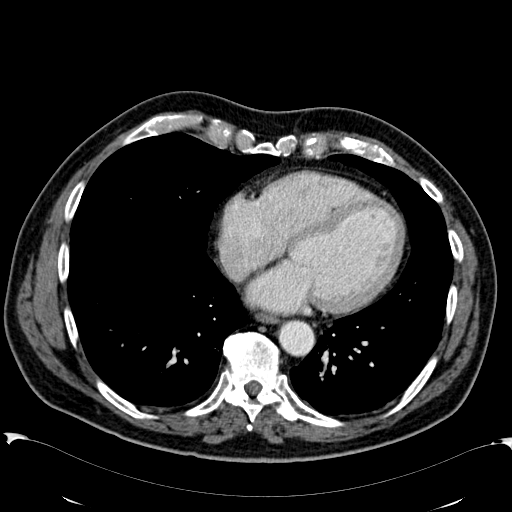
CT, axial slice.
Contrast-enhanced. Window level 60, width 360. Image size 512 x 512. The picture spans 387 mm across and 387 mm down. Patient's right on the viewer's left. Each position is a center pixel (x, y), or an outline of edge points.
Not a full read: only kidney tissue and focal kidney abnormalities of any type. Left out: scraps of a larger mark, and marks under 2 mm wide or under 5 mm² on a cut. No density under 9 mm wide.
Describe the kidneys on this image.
The slice lies above the level of the kidneys, by roughly 7 cm; no kidney tissue is cut.